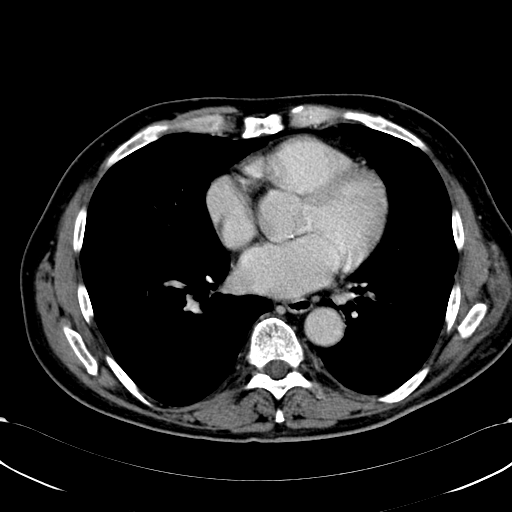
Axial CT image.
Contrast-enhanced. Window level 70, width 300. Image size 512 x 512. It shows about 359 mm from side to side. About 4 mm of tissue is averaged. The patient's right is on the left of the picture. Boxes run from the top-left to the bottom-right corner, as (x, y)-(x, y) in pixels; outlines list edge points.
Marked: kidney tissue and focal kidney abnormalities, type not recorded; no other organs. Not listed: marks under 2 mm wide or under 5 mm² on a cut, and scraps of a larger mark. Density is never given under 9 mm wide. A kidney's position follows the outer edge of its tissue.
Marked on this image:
This slice is about 13 cm above the level of the kidneys and shows no kidney.